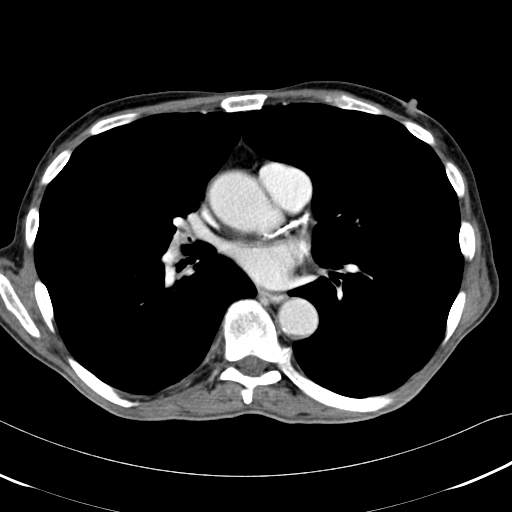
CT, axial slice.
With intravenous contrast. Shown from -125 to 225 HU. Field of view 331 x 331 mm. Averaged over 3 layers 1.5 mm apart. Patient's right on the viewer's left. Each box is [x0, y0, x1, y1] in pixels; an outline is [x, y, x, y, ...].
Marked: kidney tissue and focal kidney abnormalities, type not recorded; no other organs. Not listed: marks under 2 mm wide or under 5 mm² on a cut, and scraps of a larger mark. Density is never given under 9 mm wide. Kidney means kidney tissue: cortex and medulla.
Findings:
This slice is roughly 9 cm above the level of the kidneys and shows no kidney.